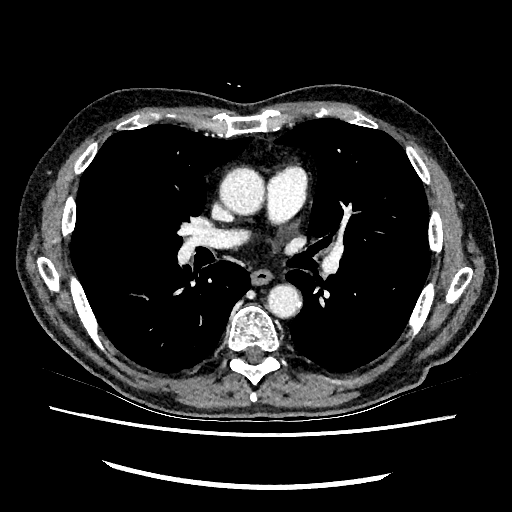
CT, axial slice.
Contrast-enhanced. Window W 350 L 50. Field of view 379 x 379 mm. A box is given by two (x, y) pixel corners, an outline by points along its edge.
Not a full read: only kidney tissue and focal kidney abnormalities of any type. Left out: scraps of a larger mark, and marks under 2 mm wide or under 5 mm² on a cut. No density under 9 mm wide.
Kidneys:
The slice lies above the level of the kidneys, by roughly 15 cm; no kidney tissue is cut.